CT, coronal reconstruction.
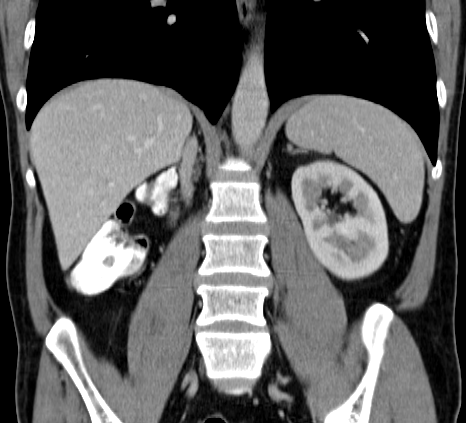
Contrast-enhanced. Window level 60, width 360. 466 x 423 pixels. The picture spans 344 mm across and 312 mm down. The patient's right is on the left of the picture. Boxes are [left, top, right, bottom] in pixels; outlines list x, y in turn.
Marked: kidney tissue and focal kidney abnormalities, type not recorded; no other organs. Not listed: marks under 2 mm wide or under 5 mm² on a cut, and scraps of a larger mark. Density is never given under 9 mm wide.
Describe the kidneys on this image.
There is no right kidney. Left kidney [290, 160, 390, 282].